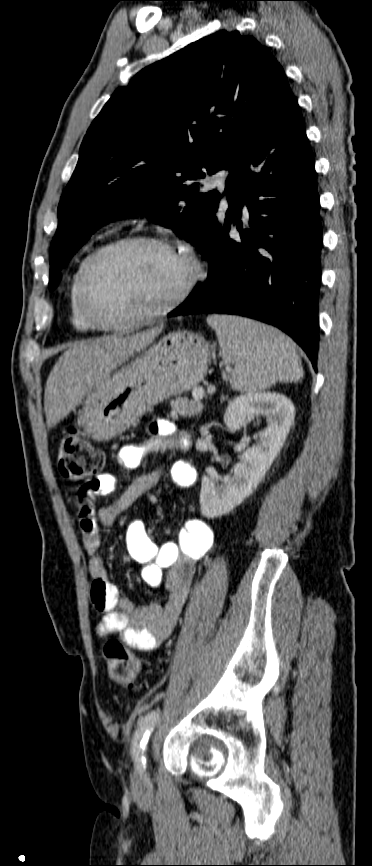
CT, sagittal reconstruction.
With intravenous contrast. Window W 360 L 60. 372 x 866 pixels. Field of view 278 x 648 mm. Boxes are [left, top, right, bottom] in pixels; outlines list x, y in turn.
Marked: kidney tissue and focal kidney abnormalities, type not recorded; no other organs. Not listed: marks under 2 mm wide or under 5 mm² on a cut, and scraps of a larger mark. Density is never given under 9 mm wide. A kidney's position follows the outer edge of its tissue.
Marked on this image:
Left kidney tissue: outline [260, 391, 276, 391, 281, 395, 285, 395, 288, 397, 295, 407, 294, 421, 273, 463, 267, 470, 263, 478, 263, 481, 228, 515, 223, 515, 221, 517, 206, 517, 202, 515, 200, 505, 200, 489, 203, 479, 207, 476, 209, 479, 217, 479, 219, 477, 224, 477, 232, 473, 234, 470, 234, 466, 239, 462, 240, 457, 244, 451, 251, 445, 254, 445, 261, 440, 261, 436, 266, 426, 265, 419, 261, 415, 253, 415, 247, 425, 240, 429, 226, 429, 224, 427, 224, 414, 227, 410, 227, 407, 233, 399, 240, 395, 245, 395, 247, 393, 258, 393].
The left kidney shows no marked focal abnormality here.